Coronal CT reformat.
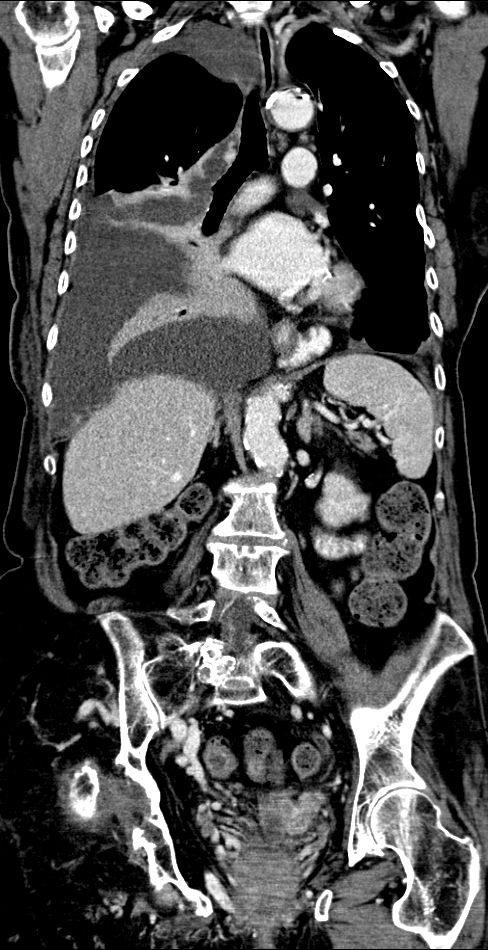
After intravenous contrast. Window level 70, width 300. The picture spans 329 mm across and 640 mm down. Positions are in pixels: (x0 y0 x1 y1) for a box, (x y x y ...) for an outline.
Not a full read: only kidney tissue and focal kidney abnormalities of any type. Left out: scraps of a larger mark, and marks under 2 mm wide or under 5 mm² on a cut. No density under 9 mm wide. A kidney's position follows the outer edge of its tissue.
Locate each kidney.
The right kidney is not seen on this cut. Left kidney (316 469 372 531).
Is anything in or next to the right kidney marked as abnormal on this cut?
No.
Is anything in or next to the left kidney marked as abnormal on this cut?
None to list on this cut.